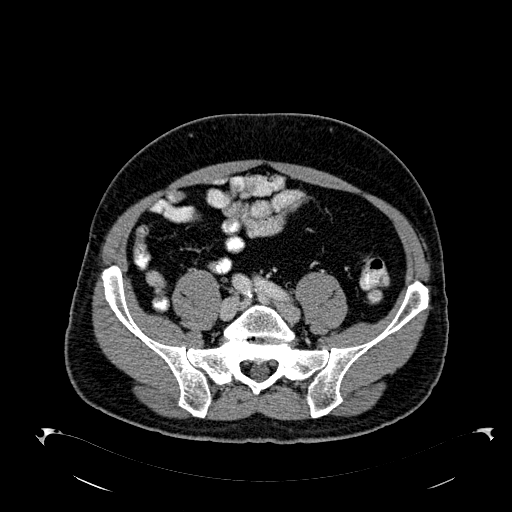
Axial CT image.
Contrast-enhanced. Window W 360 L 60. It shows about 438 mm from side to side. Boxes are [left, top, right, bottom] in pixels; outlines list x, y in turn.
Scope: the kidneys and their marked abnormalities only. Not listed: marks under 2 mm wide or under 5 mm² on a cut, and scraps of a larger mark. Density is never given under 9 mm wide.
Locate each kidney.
The slice lies below the level of the kidneys, by about 6 cm; no kidney tissue is cut.
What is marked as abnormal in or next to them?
None.